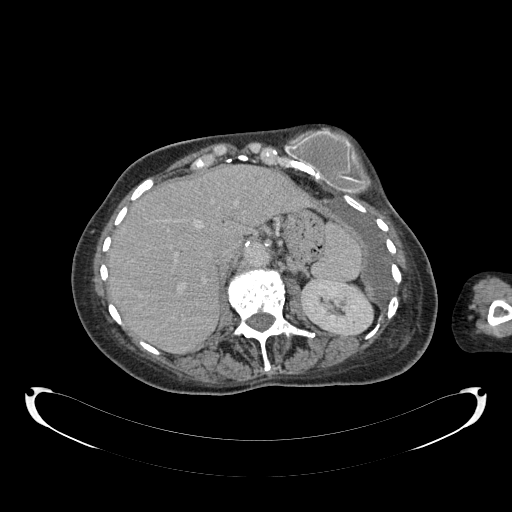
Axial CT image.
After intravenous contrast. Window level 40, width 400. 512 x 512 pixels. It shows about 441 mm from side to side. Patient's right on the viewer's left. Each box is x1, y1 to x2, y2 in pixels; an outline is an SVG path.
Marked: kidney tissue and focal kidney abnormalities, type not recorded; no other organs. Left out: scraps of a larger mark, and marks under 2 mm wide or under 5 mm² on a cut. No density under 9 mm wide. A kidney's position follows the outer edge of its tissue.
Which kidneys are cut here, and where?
No right kidney on this image. The left renal parenchyma is at x1=299 y1=276 x2=376 y2=337, at the level of its upper pole.
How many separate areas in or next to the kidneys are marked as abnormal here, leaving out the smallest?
One.
6 x 4 mm abnormality of the left kidney, at x1=338 y1=300 x2=348 y2=307.